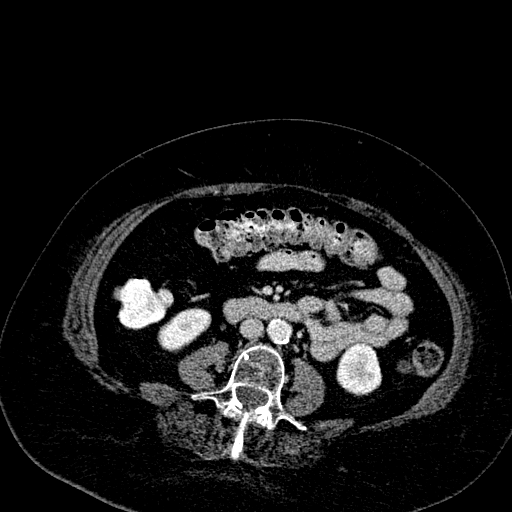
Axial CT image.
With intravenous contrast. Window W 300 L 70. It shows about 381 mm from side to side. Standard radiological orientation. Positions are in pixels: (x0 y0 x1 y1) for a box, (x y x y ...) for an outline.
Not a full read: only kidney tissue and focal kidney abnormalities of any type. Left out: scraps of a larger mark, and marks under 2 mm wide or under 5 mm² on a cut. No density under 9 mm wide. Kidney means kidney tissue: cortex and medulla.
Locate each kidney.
Right kidney tissue: outline (191 309 206 310 210 314 210 325 199 336 197 336 194 340 190 341 183 347 177 349 165 348 160 341 161 328 164 325 166 325 177 314 183 312 184 310), cut through its lower pole. Left kidney tissue: outline (356 344 366 344 374 349 376 358 378 359 379 363 380 374 382 375 379 386 374 391 369 392 368 394 353 394 346 388 342 387 339 380 337 379 337 371 339 370 341 357 347 349 350 348 352 345), at the level of its lower pole.
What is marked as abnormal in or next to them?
No focal abnormality is recorded in either kidney on this cut.